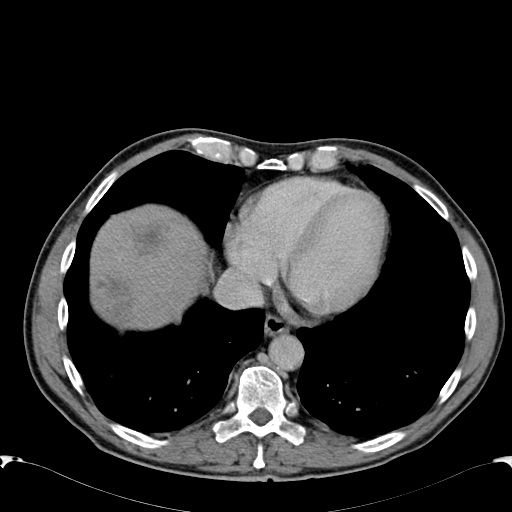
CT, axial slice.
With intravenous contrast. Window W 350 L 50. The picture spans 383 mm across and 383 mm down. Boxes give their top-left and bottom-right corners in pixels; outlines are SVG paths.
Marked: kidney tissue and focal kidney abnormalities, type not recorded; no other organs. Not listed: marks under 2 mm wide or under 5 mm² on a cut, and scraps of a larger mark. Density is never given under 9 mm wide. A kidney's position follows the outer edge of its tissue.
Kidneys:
The slice lies above the level of the kidneys, by about 5 cm; no kidney tissue is cut.